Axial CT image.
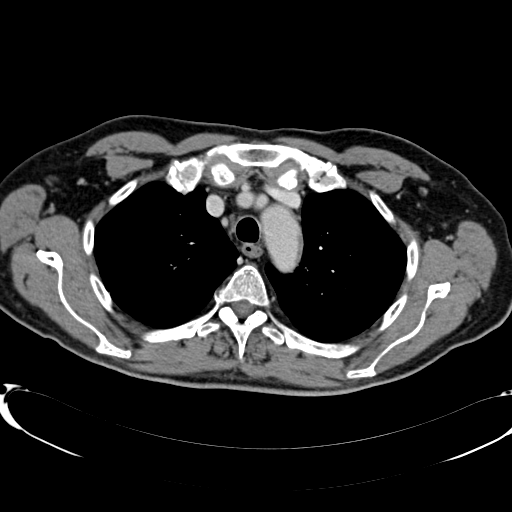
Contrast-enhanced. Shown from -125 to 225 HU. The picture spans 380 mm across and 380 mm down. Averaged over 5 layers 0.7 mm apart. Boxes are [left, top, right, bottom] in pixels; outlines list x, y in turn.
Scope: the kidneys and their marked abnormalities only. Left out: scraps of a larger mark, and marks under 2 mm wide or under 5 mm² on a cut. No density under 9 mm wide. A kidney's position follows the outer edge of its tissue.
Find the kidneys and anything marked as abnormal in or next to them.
This slice is roughly 26 cm above the level of the kidney and shows no kidney.